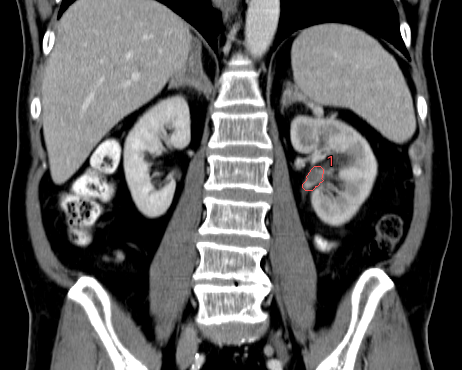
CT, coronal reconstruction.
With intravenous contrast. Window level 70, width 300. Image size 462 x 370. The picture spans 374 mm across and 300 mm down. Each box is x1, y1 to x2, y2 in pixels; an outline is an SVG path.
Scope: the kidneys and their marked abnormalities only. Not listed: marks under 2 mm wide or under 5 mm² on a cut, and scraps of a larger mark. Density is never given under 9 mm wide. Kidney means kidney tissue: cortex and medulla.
The right renal parenchyma is at x1=121 y1=95 x2=193 y2=220. Left kidney tissue: outline M298 116L314 118L331 117L336 120L342 121L353 128L366 140L375 157L377 163V174L370 195L353 218L343 225L329 226L323 223L318 218L316 212L312 207L311 195L312 191L319 185L334 186L338 188L339 187V167L345 161L346 159L341 154H328L325 152H311L307 154H299L292 145L290 135L292 122Z.
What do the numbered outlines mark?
1. Lesion in the left renal pelvis, 21 x 11 mm, about 60 HU inside.